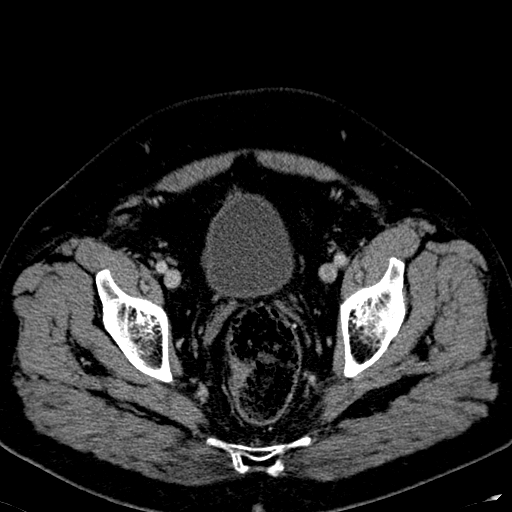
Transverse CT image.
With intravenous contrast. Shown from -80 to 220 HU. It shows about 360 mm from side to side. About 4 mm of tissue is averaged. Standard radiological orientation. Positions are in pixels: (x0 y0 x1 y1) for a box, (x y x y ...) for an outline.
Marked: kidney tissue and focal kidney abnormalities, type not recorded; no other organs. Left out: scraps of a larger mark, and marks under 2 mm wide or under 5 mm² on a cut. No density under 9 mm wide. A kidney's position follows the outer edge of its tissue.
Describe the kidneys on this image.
This slice is roughly 15 cm below the level of the kidneys and shows no kidney.